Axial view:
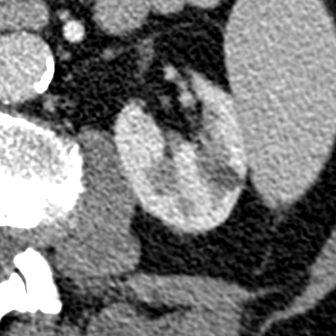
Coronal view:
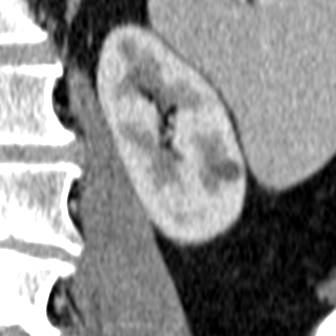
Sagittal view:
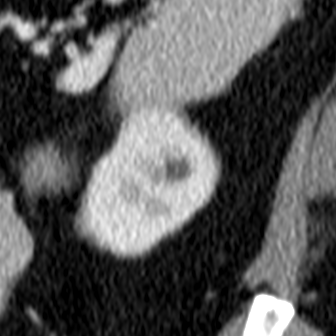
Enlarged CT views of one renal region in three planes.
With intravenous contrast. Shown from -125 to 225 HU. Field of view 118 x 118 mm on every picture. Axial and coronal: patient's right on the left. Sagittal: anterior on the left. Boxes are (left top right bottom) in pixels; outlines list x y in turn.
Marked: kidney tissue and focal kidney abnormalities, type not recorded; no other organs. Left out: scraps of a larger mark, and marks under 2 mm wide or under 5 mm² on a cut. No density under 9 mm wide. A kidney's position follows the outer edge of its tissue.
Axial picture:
Left kidney tissue: outline (196 81 204 81 219 89 233 104 237 112 243 137 244 177 240 178 239 174 232 167 225 167 213 171 212 180 214 182 227 188 240 188 233 208 223 222 217 224 213 228 203 231 180 231 177 228 169 226 157 216 151 214 138 201 132 189 130 179 123 167 123 159 115 140 113 128 115 122 119 118 119 114 125 108 138 105 141 106 159 126 161 130 161 139 168 150 191 148 199 144 203 139 203 131 201 129 203 110 197 92 193 85), cut through its mid portion.
11 x 8 mm focal lesion of the left kidney, lateral part, at (210 165 243 191).
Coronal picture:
Left kidney tissue: outline (117 24 141 24 151 32 155 39 167 50 171 53 177 54 211 86 224 106 234 126 242 156 242 165 239 166 222 156 219 156 213 162 212 172 214 176 224 178 228 181 233 181 243 174 245 178 245 196 238 218 228 229 216 237 195 244 183 244 168 236 158 228 149 216 137 191 136 185 119 153 104 114 96 85 96 72 104 42 107 39 108 34).
Focal lesion of the left kidney, lateral mid portion, 11 x 8 mm, at (209 154 243 184).
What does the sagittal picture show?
The left renal parenchyma is at (77 101 221 261).
10 x 8 mm focal lesion of the left kidney, mid portion, at (162 156 190 183).
The focal lesion at (210 165 243 191) (axial), (209 154 243 184) (coronal) and (162 156 190 183) (sagittal) is one and the same: left kidney, lateral mid portion, 11 x 8 x 9 mm (transverse x AP x craniocaudal).